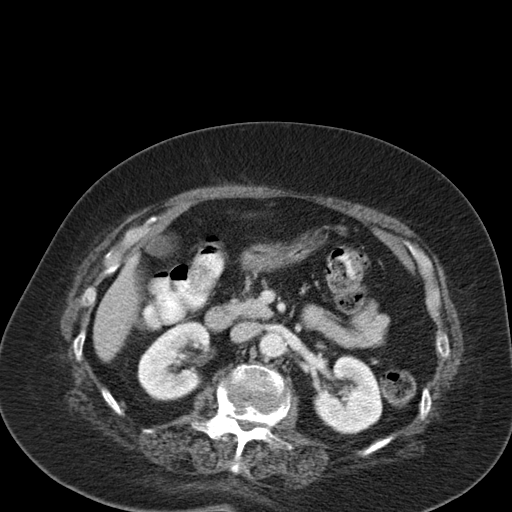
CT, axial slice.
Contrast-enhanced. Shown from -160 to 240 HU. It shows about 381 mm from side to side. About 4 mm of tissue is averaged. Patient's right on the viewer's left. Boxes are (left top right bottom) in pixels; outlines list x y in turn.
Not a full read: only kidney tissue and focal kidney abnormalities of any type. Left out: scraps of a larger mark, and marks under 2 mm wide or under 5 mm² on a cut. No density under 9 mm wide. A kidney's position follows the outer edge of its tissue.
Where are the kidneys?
Right kidney tissue: (136 321 210 402); the slice crosses its middle third. Left kidney (312 355 384 436), at the level of its middle third.
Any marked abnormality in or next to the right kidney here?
No. No abnormality is recorded in the right kidney on this cut.
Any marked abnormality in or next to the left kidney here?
No. No abnormality is recorded in the left kidney on this cut.